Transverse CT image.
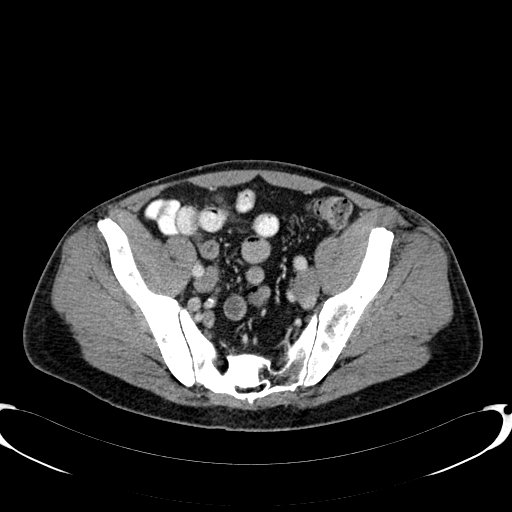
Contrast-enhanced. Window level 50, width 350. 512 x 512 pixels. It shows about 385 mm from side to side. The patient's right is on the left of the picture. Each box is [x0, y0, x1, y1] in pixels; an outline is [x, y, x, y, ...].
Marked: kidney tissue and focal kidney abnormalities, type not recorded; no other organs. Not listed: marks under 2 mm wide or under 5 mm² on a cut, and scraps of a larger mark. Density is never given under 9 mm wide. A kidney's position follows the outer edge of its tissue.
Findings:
This slice is roughly 9 cm below the level of the kidneys and shows no kidney.